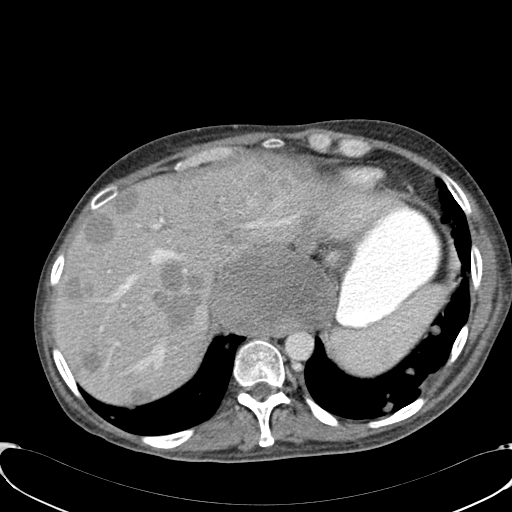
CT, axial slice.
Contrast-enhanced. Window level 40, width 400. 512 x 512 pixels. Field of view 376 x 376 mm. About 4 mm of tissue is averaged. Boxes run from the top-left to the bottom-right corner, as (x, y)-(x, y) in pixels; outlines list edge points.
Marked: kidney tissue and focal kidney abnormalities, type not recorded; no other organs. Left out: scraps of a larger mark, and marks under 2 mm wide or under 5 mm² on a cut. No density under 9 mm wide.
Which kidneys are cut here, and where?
The slice lies above the level of the kidneys, by about 5 cm; no kidney tissue is cut.
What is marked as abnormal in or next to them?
None.